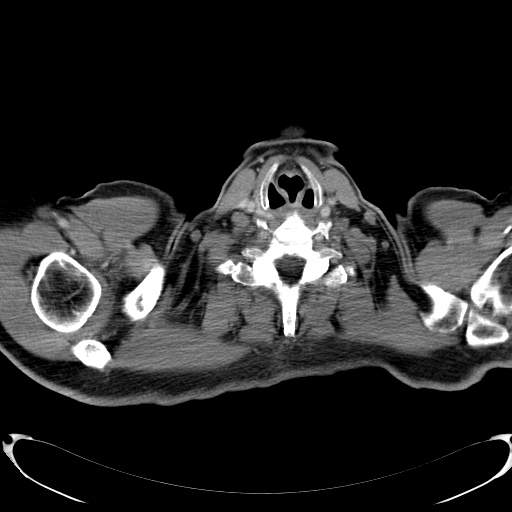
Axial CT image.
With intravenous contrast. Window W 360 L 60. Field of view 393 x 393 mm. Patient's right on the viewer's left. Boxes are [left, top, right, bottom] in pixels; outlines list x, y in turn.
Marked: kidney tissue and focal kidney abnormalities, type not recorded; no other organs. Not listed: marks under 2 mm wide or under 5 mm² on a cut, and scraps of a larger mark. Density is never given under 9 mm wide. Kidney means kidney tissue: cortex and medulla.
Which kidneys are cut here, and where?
No kidney is on this slice, which lies about 31 cm above the level of the kidneys.
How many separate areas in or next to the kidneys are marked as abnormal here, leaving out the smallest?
None.